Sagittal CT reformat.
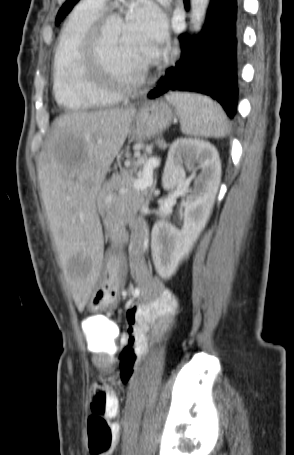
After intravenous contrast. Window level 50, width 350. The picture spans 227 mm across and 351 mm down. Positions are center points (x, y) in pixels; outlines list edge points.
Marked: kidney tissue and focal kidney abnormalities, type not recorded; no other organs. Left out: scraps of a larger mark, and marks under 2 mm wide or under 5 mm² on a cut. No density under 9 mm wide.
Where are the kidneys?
Left kidney tissue: outline (190, 137) (207, 140) (217, 150) (216, 153) (221, 162) (221, 184) (215, 202) (207, 219) (207, 223) (201, 229) (189, 253) (185, 255) (178, 264) (174, 274) (170, 278) (166, 278) (159, 273) (155, 266) (155, 262) (152, 256) (152, 229) (153, 224) (156, 222) (168, 222) (179, 231) (182, 229) (186, 215) (186, 200) (194, 185) (194, 174) (198, 171) (199, 165) (197, 163) (195, 164) (193, 172) (188, 168) (185, 171) (184, 176) (188, 183) (188, 187) (186, 188) (187, 190) (184, 190) (181, 187) (175, 189) (165, 187) (163, 184) (165, 174) (164, 169) (167, 166) (166, 162) (168, 160) (171, 144) (175, 140).
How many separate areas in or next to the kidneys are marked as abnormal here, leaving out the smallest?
None.
The left kidney shows no marked focal lesion here.